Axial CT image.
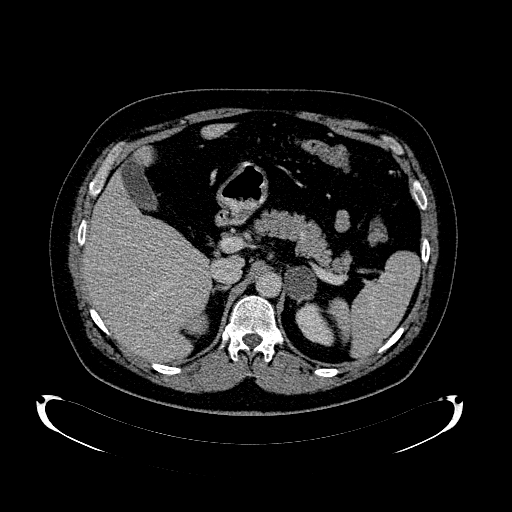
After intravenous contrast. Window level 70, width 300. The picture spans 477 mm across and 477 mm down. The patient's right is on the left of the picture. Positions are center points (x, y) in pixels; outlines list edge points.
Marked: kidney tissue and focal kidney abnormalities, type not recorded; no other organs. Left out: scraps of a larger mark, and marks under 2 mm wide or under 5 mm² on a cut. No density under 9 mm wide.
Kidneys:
Right kidney tissue: outline (199, 315) (207, 317) (208, 321) (207, 327) (205, 332) (202, 335) (191, 334) (188, 332) (187, 323) (193, 316), cut through its upper pole. Left kidney tissue: outline (308, 304) (313, 304) (316, 306) (321, 317) (332, 328) (335, 335) (334, 345) (325, 346) (322, 345) (321, 343) (311, 341) (303, 334) (301, 329) (298, 327) (296, 322) (296, 312) (298, 309); the slice crosses its upper pole.
No focal abnormality is marked in either kidney on this image.